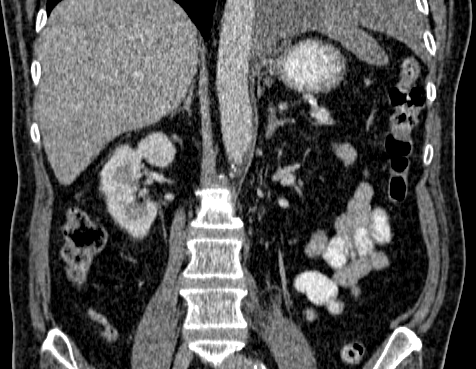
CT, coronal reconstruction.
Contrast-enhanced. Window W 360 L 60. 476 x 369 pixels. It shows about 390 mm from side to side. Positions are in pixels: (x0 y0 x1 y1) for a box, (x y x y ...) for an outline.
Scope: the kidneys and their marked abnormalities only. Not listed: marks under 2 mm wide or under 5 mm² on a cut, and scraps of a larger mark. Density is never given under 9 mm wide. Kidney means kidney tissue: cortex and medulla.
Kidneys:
Right kidney tissue: outline (154 133 162 133 171 141 175 148 175 155 174 159 167 168 158 168 146 159 140 162 141 177 137 184 137 190 135 195 136 202 140 204 142 203 145 200 145 198 151 198 153 201 156 202 157 217 153 222 148 234 144 238 139 240 132 238 122 227 115 223 109 214 107 208 107 200 101 190 101 172 103 167 118 148 122 146 129 146 131 148 135 149 143 139). No left kidney on this image.
The right kidney shows no marked abnormality here.